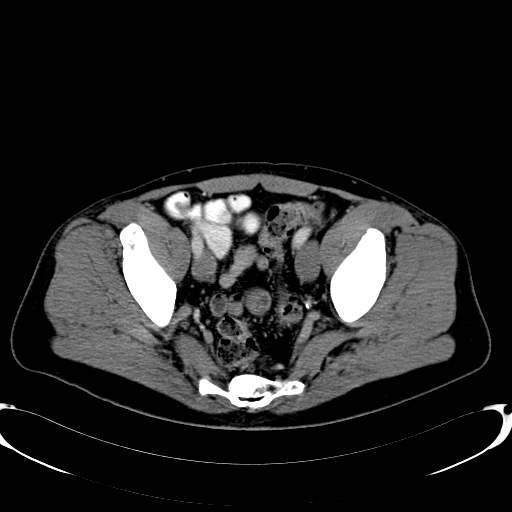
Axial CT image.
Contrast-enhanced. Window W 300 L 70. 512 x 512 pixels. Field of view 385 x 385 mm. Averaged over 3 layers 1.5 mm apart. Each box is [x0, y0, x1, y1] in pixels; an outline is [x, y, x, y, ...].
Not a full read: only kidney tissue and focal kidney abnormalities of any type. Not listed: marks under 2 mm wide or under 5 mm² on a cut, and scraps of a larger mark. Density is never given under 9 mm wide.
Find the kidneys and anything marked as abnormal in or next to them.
No kidney is on this slice, which lies roughly 12 cm below the level of the kidneys.